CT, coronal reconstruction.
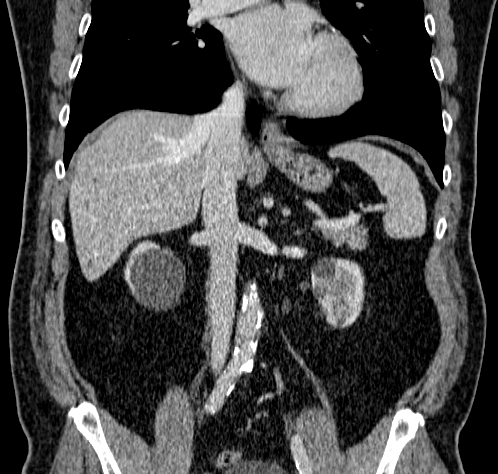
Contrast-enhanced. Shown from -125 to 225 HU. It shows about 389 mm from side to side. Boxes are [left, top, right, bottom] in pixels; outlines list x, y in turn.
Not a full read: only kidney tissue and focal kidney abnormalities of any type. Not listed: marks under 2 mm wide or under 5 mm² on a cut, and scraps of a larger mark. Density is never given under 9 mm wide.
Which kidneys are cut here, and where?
Right kidney tissue: outline [141, 242, 151, 242, 153, 244, 156, 244, 158, 248, 153, 248, 151, 250, 144, 250, 141, 254, 136, 256, 135, 257, 135, 262, 130, 271, 130, 277, 132, 283, 134, 285, 135, 292, 142, 302, 140, 303, 129, 291, 128, 283, 125, 275, 125, 269, 129, 255, 133, 252, 135, 248]. Left kidney tissue: outline [333, 258, 350, 259, 358, 265, 362, 271, 363, 276, 362, 311, 360, 312, 358, 318, 350, 326, 343, 329, 341, 326, 345, 323, 344, 319, 340, 319, 338, 321, 338, 329, 327, 322, 326, 316, 323, 312, 321, 303, 319, 300, 323, 298, 326, 292, 326, 288, 324, 286, 312, 287, 312, 274, 318, 278, 334, 277, 336, 262, 333, 261].
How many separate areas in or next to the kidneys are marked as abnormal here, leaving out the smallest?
Five.
The right kidney has a lesion of 51 x 43 mm, medial part, outline [151, 248, 162, 248, 164, 250, 169, 250, 169, 252, 174, 255, 186, 269, 185, 282, 183, 285, 179, 301, 176, 307, 168, 309, 166, 311, 151, 311, 148, 309, 135, 293, 130, 278, 130, 269, 135, 260, 135, 256, 141, 253, 143, 250, 149, 250]; average density 10 HU, darker than the nearby kidney tissue (about 110 HU).
20 x 17 mm lesion of the left kidney, medial part, at [311, 256, 338, 279]; about 5 HU inside, close to water in density, lower than the kidney tissue beside it (about 80 HU).
Lesion of the left kidney, medial part, 12 x 11 mm, at [312, 285, 328, 301]; mean about 35 HU, hypodense to the adjacent parenchyma (85 HU).
Lesion of the left kidney, at [336, 318, 347, 327]; only its edge is cut here.
Lesion of the left kidney, at [341, 283, 347, 288]; seen only at its margin on this cut.